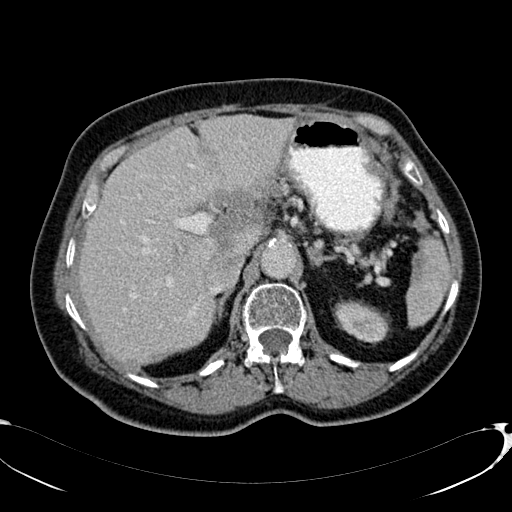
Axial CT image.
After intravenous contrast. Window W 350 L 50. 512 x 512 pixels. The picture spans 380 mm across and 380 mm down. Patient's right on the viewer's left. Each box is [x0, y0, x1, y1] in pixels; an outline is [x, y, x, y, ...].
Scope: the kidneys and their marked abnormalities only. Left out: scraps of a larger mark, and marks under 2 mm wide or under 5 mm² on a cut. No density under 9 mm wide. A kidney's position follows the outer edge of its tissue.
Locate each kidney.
No right kidney on this image. Left kidney tissue: [335, 300, 389, 344], at the level of its upper third.
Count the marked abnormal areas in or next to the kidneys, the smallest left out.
None.
No focal abnormality is recorded in the left kidney on this cut.